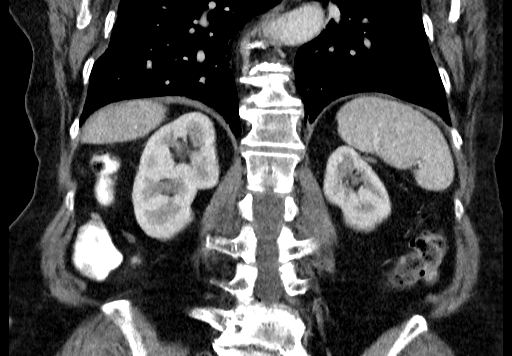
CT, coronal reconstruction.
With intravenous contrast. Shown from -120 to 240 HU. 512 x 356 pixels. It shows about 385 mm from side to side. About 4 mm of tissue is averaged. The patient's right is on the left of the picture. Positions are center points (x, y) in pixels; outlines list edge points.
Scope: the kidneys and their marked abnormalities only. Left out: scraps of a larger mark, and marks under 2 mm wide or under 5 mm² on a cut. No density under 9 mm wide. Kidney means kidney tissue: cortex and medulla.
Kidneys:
Right kidney tissue: outline (198, 111) (203, 113) (213, 122) (216, 159) (219, 167) (218, 183) (212, 188) (200, 189) (197, 191) (192, 204) (191, 219) (186, 227) (169, 238) (160, 239) (150, 236) (143, 230) (134, 213) (132, 194) (134, 191) (134, 184) (138, 171) (139, 161) (148, 140) (161, 127) (174, 121) (186, 113). Left kidney tissue: outline (340, 146) (349, 146) (359, 153) (379, 178) (389, 197) (391, 206) (390, 214) (379, 224) (369, 230) (360, 230) (351, 227) (346, 221) (340, 208) (337, 205) (333, 204) (325, 196) (323, 190) (323, 182) (326, 175) (329, 158) (331, 154).
No focal abnormality is recorded in either kidney on this cut.